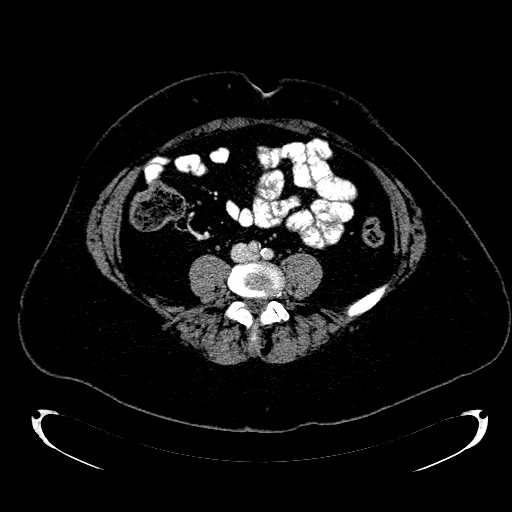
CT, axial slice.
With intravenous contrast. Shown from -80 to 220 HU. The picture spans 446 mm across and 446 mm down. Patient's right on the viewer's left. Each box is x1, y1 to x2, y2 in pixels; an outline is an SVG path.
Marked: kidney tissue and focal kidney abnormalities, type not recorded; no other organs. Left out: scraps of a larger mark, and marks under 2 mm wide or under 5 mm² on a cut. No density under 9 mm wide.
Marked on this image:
No kidney is on this slice, which lies less than 3 cm below the level of the kidneys.